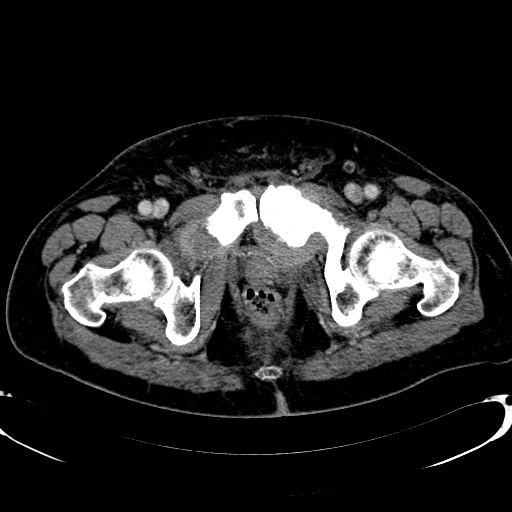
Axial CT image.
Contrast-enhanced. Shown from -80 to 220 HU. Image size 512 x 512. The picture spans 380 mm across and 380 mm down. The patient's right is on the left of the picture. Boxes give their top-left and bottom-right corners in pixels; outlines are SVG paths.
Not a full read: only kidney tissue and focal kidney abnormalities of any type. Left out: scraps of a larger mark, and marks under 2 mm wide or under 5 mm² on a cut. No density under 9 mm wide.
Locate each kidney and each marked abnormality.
This slice is about 19 cm below the level of the kidneys and shows no kidney.